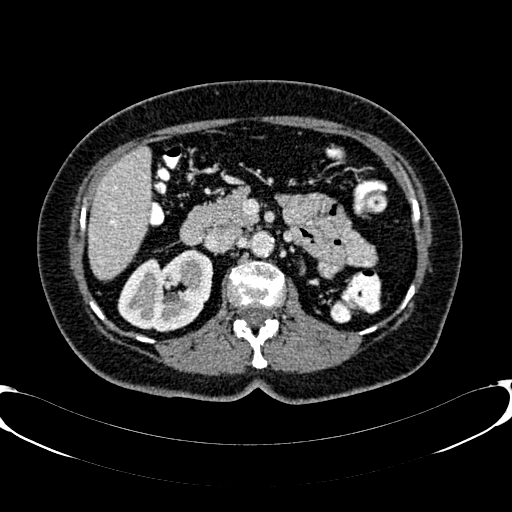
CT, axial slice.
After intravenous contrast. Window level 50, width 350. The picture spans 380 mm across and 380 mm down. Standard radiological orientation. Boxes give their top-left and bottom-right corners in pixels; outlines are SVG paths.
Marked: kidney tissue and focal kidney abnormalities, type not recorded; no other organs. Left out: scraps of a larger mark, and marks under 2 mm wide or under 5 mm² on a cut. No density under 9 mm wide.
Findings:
Right kidney tissue: outline M189 249H196L199 250V252H203L211 260L213 264L212 286L210 296L204 304L203 310L198 317L186 326L169 332H157L154 329H139L120 317L117 306L121 296L120 295L129 276L135 268L151 258H155L157 260V263L161 267H163L174 260L182 252Z. The left kidney is absent.
No focal lesion is recorded in the right kidney on this cut.